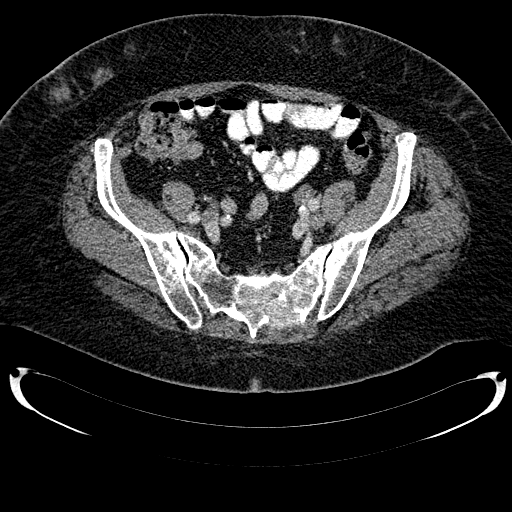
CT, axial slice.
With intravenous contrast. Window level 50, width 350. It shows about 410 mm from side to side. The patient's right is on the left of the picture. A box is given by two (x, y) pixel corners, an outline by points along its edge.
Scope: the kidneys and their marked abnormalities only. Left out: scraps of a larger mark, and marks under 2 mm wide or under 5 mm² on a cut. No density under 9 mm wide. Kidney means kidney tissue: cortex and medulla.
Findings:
No kidney is on this slice, which lies roughly 7 cm below the level of the kidney.